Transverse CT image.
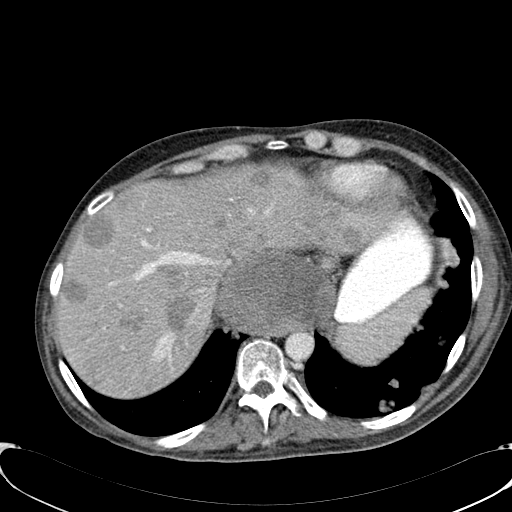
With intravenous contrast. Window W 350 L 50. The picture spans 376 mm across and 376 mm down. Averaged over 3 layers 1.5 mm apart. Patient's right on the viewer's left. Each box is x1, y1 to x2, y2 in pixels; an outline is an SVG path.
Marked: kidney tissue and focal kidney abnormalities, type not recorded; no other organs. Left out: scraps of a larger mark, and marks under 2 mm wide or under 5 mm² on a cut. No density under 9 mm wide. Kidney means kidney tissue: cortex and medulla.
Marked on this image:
This slice is roughly 6 cm above the level of the kidneys and shows no kidney.